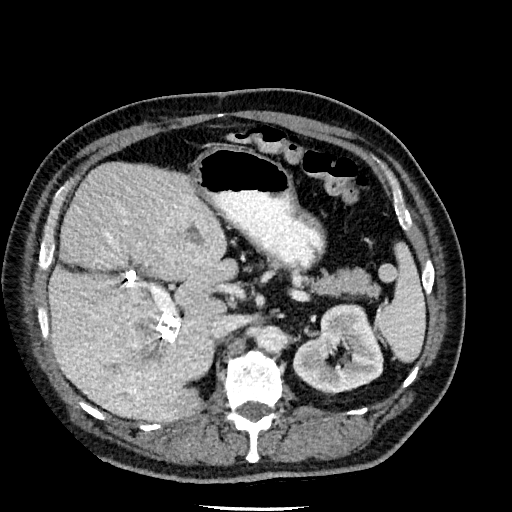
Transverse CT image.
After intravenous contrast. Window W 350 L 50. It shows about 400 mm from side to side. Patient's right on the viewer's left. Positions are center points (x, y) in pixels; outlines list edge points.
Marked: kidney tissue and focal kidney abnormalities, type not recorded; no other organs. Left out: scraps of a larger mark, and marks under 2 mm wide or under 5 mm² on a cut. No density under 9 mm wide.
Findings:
The right renal fossa holds no kidney. Left kidney tissue: outline (340, 307) (358, 307) (363, 310) (366, 321) (372, 330) (378, 344) (378, 348) (382, 357) (382, 368) (380, 373) (376, 377) (366, 383) (350, 389) (352, 390) (341, 390) (339, 392) (328, 393) (326, 391) (322, 391) (304, 380) (297, 371) (295, 371) (294, 360) (303, 346) (307, 345) (309, 342) (315, 342) (321, 337) (322, 320) (327, 312) (332, 309).
No focal lesion is recorded in the left kidney on this cut.